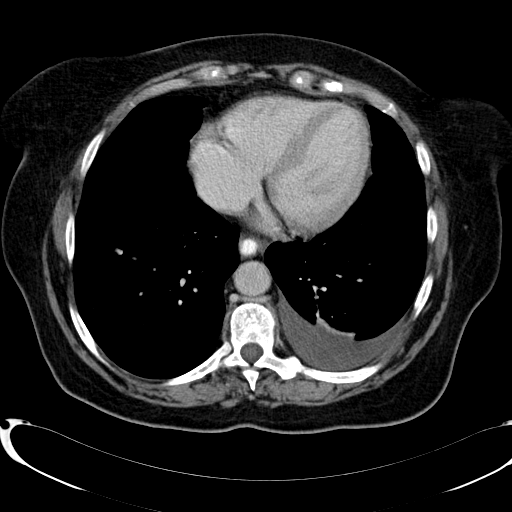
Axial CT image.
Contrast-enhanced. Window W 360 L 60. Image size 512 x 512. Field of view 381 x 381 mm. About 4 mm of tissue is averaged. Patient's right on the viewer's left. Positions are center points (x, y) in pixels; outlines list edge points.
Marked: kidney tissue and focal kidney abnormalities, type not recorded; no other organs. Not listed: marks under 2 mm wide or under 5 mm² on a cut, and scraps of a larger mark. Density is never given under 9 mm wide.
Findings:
No kidney is on this slice, which lies about 6 cm above the level of the kidneys.